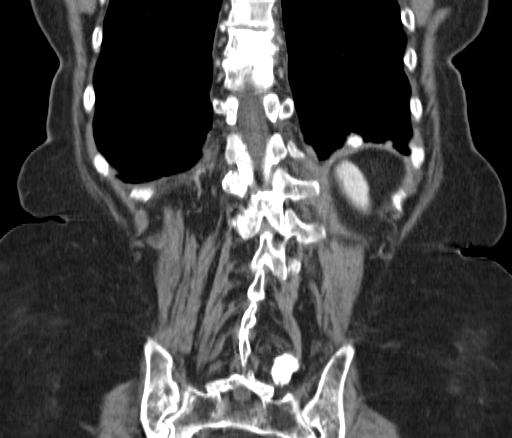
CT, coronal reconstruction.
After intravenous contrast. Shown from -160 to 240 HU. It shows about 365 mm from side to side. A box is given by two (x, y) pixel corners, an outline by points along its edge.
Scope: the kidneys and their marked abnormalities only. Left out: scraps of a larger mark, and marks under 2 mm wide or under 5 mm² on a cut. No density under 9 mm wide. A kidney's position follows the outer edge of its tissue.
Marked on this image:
The right kidney is not seen on this cut. Left kidney tissue: outline (344, 162) (350, 162) (357, 167) (368, 185) (369, 205) (365, 209) (357, 207) (346, 196) (337, 178) (337, 169).
No focal abnormality is marked in the left kidney on this image.